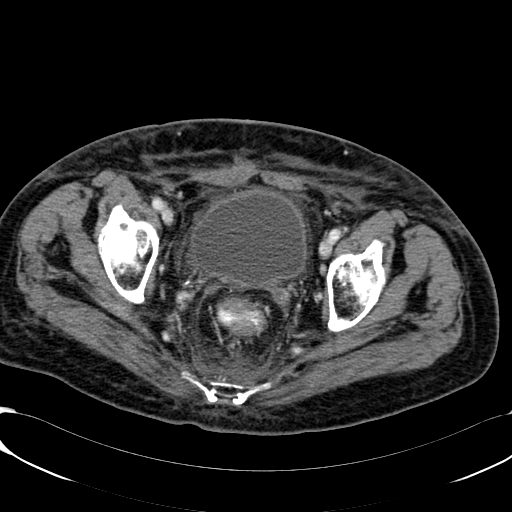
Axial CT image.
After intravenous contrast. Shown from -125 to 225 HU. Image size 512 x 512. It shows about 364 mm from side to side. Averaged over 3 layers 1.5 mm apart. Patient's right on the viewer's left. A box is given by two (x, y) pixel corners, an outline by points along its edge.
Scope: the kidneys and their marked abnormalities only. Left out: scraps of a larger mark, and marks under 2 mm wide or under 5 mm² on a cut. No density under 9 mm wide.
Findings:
The slice lies below the level of the kidneys, by roughly 12 cm; no kidney tissue is cut.